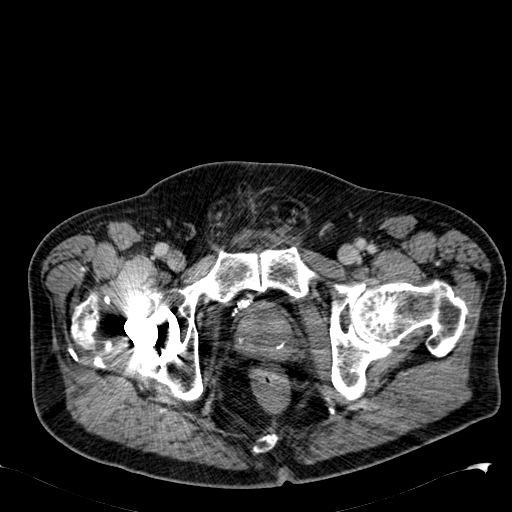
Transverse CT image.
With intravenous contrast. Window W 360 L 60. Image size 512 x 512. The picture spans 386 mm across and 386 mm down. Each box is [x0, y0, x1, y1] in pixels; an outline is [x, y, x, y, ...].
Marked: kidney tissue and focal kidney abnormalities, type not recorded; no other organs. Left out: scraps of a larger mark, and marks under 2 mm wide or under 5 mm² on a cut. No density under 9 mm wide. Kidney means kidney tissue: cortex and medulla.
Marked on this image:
This slice is roughly 16 cm below the level of the kidney and shows no kidney.